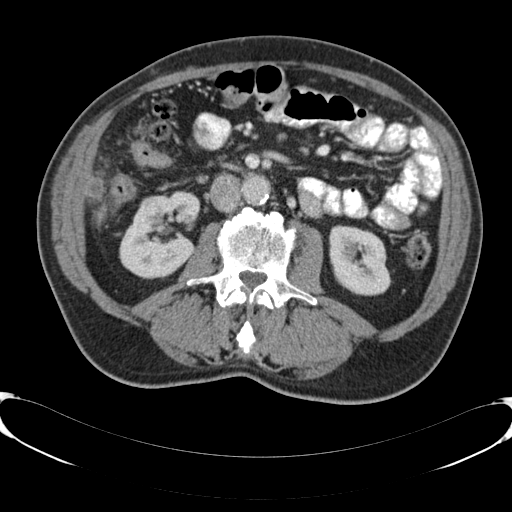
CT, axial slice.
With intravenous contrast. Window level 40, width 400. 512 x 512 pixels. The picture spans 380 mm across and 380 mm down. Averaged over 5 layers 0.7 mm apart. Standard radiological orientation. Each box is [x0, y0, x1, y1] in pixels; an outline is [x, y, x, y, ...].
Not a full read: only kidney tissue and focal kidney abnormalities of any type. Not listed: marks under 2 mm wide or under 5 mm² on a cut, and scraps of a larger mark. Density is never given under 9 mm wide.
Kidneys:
Right kidney [118, 190, 202, 279], cut through its middle third. The left renal parenchyma is at [328, 223, 392, 297], cut through its lower third.
No focal abnormality is marked in the left kidney on this image.